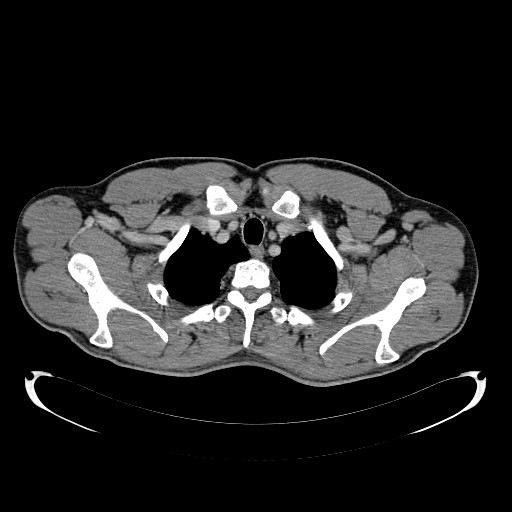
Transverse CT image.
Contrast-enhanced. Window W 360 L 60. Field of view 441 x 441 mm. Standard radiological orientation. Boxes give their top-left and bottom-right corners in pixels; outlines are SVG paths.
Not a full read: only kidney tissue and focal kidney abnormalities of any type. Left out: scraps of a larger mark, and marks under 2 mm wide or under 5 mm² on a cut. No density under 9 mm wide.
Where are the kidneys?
No kidney is on this slice, which lies about 27 cm above the level of the kidneys.
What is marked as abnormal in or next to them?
None.